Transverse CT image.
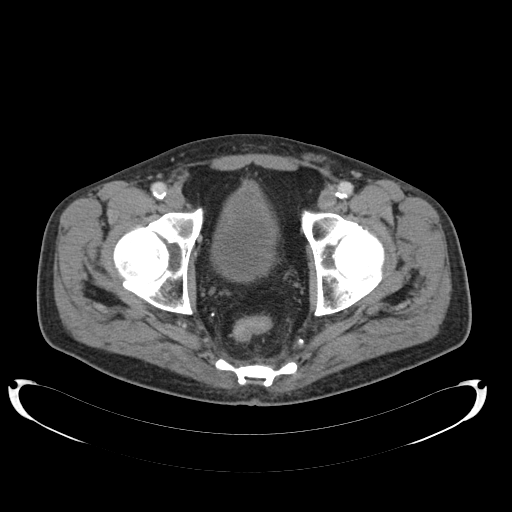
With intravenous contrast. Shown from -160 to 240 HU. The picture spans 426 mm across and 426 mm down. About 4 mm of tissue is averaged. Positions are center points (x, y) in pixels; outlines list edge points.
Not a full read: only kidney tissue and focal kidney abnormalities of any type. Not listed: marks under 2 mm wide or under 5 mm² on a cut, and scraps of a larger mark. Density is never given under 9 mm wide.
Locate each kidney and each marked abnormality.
The slice lies below the level of the kidneys, by about 15 cm; no kidney tissue is cut.